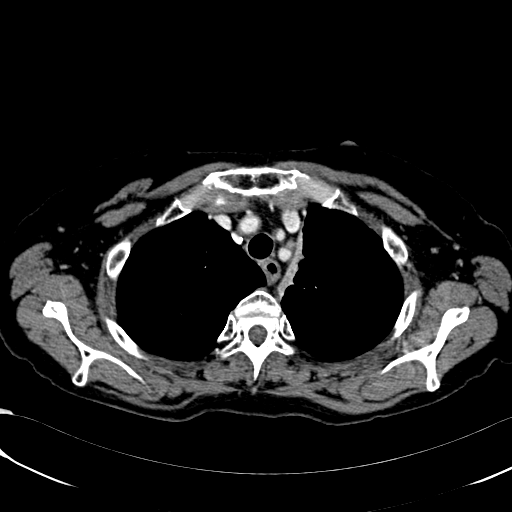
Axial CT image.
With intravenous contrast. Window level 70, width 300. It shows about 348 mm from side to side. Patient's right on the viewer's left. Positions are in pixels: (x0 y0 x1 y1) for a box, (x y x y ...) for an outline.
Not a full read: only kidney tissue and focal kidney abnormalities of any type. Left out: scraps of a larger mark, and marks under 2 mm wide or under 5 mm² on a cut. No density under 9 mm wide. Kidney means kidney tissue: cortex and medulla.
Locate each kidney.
This slice is roughly 23 cm above the level of the kidneys and shows no kidney.
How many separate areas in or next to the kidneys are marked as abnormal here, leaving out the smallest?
None.